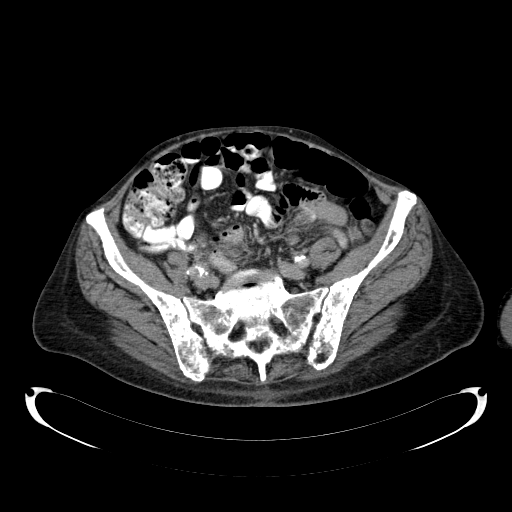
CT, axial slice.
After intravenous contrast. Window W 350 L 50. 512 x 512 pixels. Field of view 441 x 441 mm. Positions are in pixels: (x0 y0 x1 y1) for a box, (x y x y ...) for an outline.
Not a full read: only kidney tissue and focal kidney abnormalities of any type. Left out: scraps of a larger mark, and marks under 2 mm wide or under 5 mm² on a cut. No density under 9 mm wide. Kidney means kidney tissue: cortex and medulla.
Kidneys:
No kidney is on this slice, which lies less than 3 cm below the level of the kidneys.